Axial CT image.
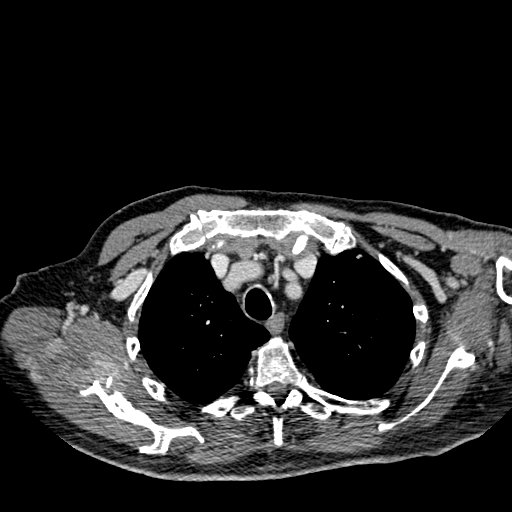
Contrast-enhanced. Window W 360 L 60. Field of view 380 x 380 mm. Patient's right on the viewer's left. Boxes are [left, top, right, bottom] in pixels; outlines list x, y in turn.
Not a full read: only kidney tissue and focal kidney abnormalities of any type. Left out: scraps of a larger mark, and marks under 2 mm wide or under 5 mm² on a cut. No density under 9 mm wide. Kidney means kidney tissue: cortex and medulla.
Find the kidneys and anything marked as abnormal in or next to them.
No kidney is on this slice, which lies about 23 cm above the level of the kidney.